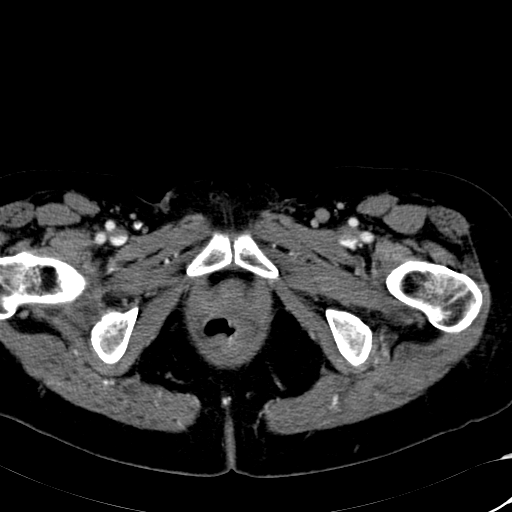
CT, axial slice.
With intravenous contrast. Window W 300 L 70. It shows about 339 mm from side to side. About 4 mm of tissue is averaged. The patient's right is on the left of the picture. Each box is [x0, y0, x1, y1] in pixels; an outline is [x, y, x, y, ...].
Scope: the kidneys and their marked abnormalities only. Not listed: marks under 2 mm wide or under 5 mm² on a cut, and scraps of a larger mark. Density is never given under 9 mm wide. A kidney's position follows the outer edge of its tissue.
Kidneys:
The slice lies below the level of the kidney, by roughly 20 cm; no kidney tissue is cut.